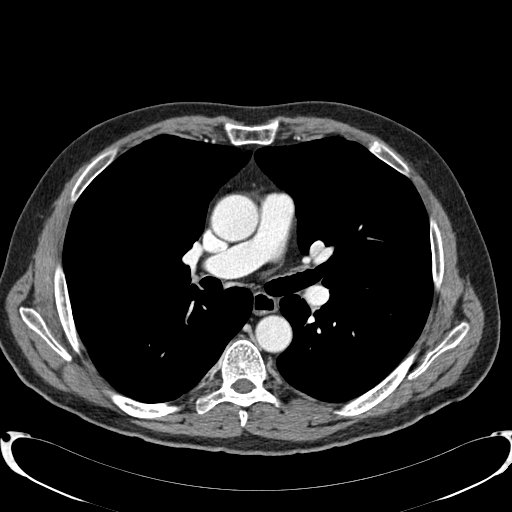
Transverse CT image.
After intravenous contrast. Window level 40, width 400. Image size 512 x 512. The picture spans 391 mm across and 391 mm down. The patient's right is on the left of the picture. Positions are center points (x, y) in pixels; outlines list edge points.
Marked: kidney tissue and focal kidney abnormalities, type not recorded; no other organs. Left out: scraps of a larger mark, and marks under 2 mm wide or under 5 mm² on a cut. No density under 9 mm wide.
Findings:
The slice lies above the level of the kidney, by about 18 cm; no kidney tissue is cut.